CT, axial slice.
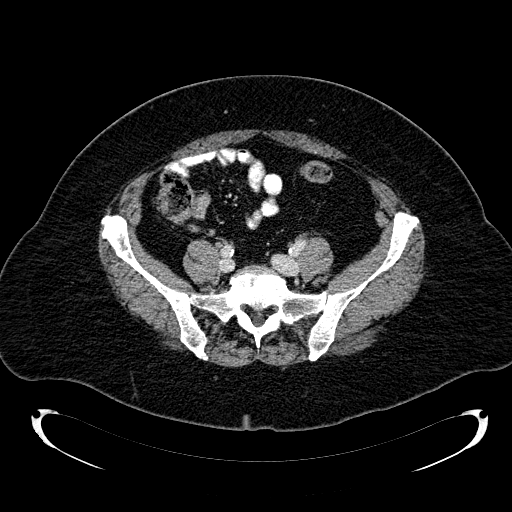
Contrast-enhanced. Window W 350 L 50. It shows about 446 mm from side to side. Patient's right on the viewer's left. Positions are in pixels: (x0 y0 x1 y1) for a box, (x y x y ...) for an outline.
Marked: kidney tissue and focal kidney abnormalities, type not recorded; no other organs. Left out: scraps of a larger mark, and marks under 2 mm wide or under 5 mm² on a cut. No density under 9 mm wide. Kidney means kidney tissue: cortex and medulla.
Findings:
No kidney is on this slice, which lies roughly 6 cm below the level of the kidneys.